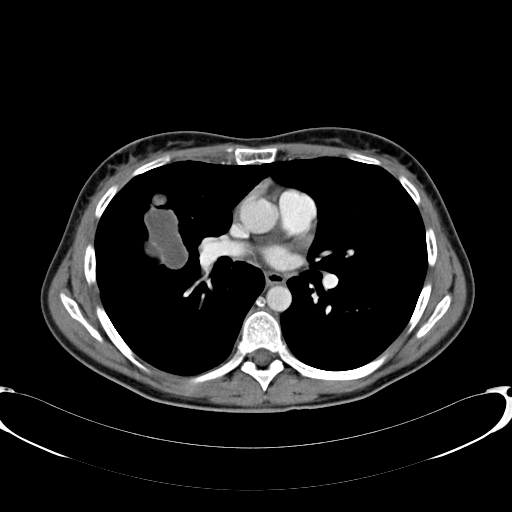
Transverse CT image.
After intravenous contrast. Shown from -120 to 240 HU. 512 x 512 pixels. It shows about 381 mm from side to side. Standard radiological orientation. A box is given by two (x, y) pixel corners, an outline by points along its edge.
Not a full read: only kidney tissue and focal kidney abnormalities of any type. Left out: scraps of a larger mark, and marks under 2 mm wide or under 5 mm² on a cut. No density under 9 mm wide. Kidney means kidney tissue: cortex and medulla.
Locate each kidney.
The slice lies above the level of the kidneys, by roughly 12 cm; no kidney tissue is cut.
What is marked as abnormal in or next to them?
None.